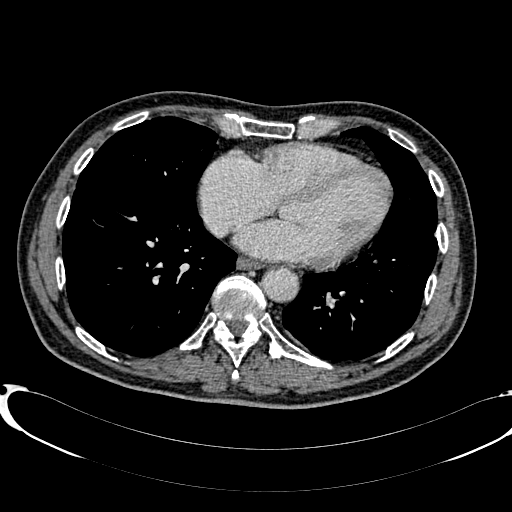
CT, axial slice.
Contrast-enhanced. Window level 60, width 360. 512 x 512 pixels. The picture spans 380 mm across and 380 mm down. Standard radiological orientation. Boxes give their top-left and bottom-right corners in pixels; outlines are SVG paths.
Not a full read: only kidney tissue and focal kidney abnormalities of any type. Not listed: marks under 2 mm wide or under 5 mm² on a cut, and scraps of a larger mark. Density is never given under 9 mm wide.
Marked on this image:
The slice lies above the level of the kidney, by roughly 13 cm; no kidney tissue is cut.